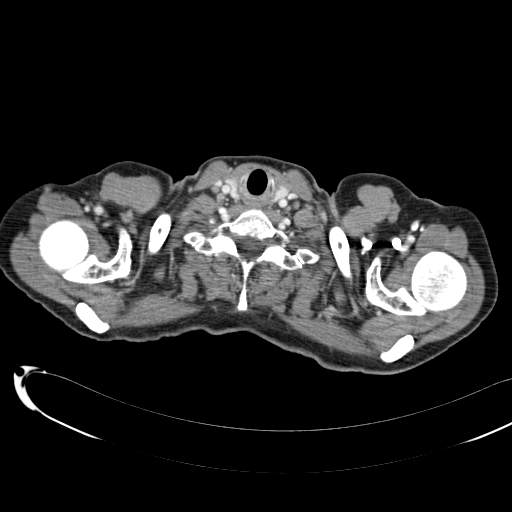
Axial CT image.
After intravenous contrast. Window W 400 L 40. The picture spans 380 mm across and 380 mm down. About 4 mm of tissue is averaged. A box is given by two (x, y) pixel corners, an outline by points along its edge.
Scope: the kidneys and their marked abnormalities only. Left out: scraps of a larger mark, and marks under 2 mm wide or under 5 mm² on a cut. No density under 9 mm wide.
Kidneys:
The slice lies above the level of the kidneys, by roughly 25 cm; no kidney tissue is cut.